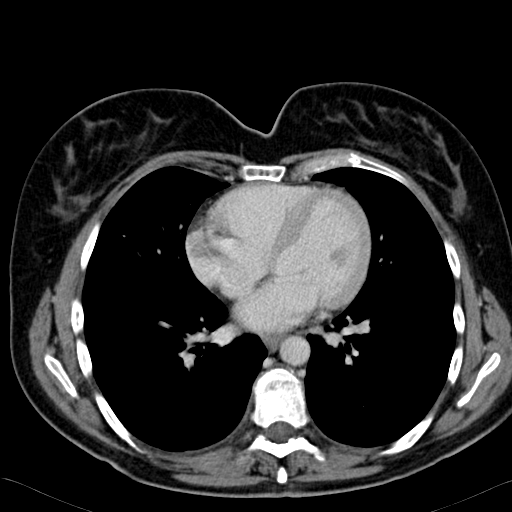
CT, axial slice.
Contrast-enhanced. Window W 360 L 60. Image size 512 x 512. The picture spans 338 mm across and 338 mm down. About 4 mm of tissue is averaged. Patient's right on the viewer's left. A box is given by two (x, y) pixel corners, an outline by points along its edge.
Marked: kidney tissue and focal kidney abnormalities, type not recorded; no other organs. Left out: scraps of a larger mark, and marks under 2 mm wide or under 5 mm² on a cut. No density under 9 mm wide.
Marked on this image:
The slice lies above the level of the kidneys, by about 8 cm; no kidney tissue is cut.